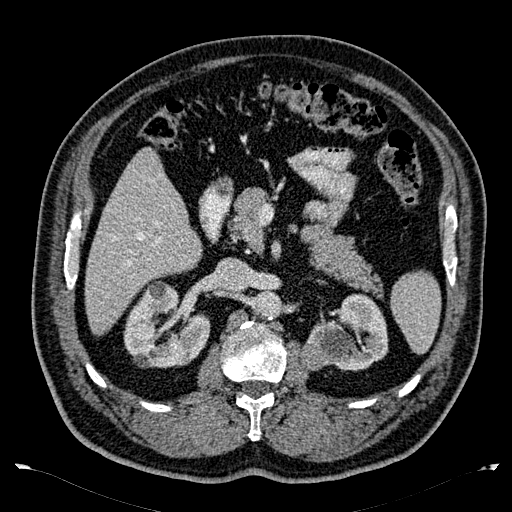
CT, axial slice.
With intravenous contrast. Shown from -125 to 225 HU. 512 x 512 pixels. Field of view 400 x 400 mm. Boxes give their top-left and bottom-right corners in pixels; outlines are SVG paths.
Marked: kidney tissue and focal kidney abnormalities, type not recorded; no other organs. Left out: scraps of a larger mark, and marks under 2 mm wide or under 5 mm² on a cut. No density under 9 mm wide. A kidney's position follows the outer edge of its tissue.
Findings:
Right kidney tissue: outline M167 286L174 288L177 293L178 301L176 307L171 312H164L156 317L155 332L153 337L154 342L157 345H158L179 337L186 329L191 320L197 316H203L209 322L210 334L205 346L200 353L194 359L187 363L173 366H151V362L149 358L153 359L157 356L156 352L152 348L149 351V354L145 352H142L132 356L129 352L125 342L127 319L133 307L136 305L139 306L141 304L140 299L147 290L148 293L154 299L161 301L167 290Z. Left kidney tissue: in two parts, outline M328 321H335L342 331L336 329H329L324 333L322 336V340L326 352L325 353L314 344L308 343V339L312 330L317 324L325 323Z and outline M352 295H362L367 297L377 306L387 327L388 352L381 359L365 369L344 370L332 365H324L325 355L331 360L340 359L353 347L357 349H360L365 343L367 337L365 332H353L346 328L339 320L340 310L344 302L348 297Z; the slice crosses its upper pole.
- 15 mm lesion of the right kidney, posterolateral part, at x1=131 y1=351 x2=152 y2=370; about 10 HU inside, hypodense to the adjacent parenchyma (115 HU).
- Right renal lesion, at x1=136 y1=299 x2=142 y2=307; only its edge is cut here.
- Lesion of the right kidney, anterior part, 16 mm, at x1=147 y1=280 x2=168 y2=302; attenuation near 20 HU, hypodense to the adjacent parenchyma (100 HU).
- 8 mm lesion of the right kidney, at x1=148 y1=347 x2=158 y2=360.
- Lesion of the right kidney, at x1=185 y1=351 x2=191 y2=358; seen only at its margin on this cut.
- 22 mm lesion of the left kidney, at x1=300 y1=342 x2=326 y2=371; about 65 HU inside, similar to the adjacent parenchyma (70 HU).
- Lesion of the left kidney, medial part, 26 mm, at x1=321 y1=328 x2=355 y2=361; mean about 10 HU, lower than the kidney tissue beside it (about 70 HU).